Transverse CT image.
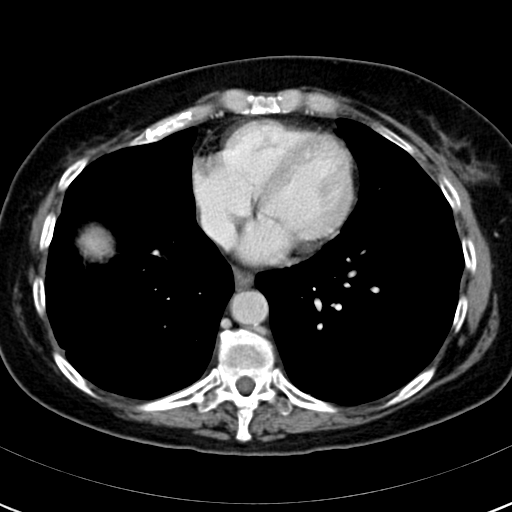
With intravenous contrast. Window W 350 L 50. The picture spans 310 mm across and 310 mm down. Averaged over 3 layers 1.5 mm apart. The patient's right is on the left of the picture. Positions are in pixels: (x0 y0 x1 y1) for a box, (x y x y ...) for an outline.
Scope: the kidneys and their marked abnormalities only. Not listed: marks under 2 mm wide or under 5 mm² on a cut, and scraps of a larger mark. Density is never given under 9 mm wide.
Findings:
The slice lies above the level of the kidneys, by roughly 7 cm; no kidney tissue is cut.